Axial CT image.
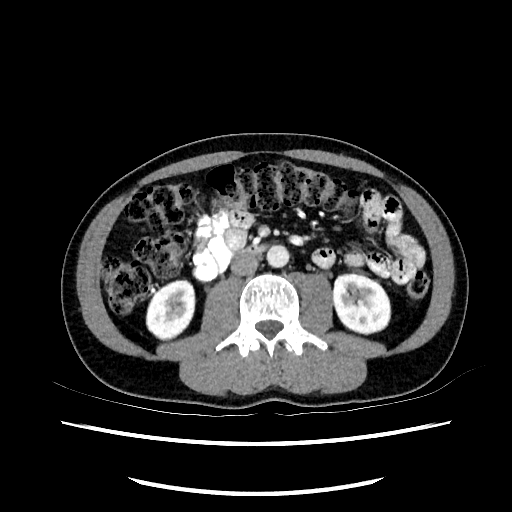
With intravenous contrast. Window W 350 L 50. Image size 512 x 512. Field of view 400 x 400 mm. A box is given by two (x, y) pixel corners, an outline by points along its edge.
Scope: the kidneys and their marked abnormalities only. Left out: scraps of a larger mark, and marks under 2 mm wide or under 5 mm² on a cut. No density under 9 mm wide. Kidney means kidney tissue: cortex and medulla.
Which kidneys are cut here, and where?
Right kidney (146, 279)-(197, 341), at the level of its lower pole. The left renal parenchyma is at (331, 272)-(392, 336), cut through its lower pole.
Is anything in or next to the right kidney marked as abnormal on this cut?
No. No focal abnormality is marked in the right kidney on this image.
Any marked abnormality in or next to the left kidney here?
No. No focal abnormality is recorded in the left kidney on this cut.